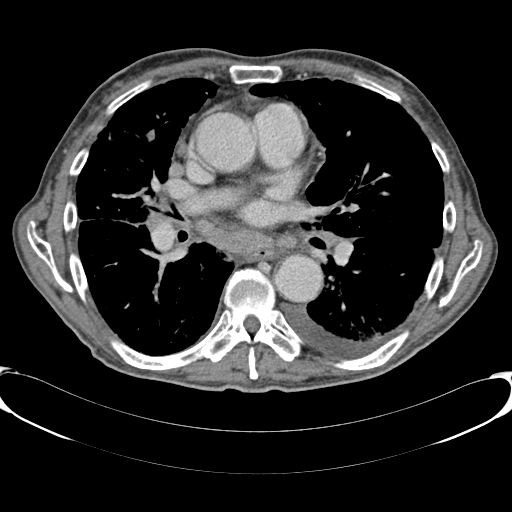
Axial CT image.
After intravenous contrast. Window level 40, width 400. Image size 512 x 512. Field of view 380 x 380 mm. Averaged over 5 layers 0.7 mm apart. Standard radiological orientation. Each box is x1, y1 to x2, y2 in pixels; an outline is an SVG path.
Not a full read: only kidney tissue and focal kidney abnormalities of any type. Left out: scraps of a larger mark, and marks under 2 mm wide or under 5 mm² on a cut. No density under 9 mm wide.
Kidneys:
No kidney is on this slice, which lies about 12 cm above the level of the kidneys.